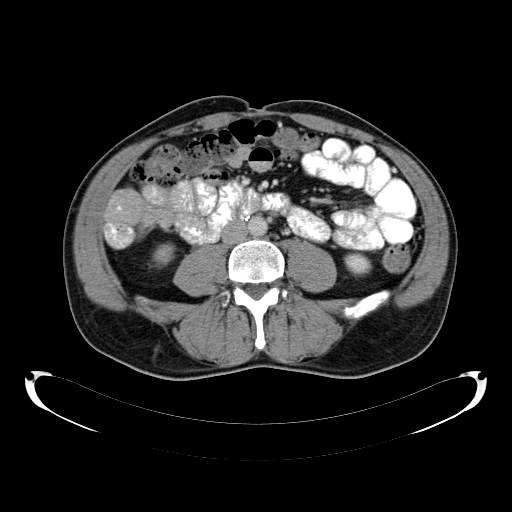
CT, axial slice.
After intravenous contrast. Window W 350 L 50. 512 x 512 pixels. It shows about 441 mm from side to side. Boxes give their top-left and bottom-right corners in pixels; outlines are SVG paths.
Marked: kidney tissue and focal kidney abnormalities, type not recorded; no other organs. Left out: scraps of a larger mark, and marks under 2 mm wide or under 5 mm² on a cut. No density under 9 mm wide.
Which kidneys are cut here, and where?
The right renal parenchyma is at x1=151 y1=242 x2=176 y2=267; the slice crosses its lower pole. Left kidney tissue: x1=343 y1=252 x2=372 y2=277, cut through its lower pole.
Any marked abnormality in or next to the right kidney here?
No. No lesion is recorded in the right kidney on this cut.
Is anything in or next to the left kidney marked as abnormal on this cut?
No. No lesion is recorded in the left kidney on this cut.